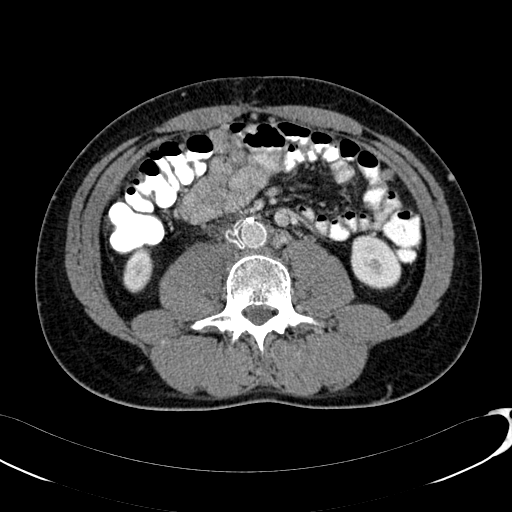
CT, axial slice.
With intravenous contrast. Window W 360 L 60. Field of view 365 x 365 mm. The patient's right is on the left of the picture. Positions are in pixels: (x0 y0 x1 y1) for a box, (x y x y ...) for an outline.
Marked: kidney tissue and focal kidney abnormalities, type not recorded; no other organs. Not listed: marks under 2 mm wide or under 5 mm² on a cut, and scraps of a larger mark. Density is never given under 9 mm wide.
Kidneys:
Right kidney tissue: (123 249 155 294); the slice crosses its lower third. Left kidney tissue: (350 234 403 290); the slice crosses its lower third.
No focal lesion is recorded in either kidney on this cut.